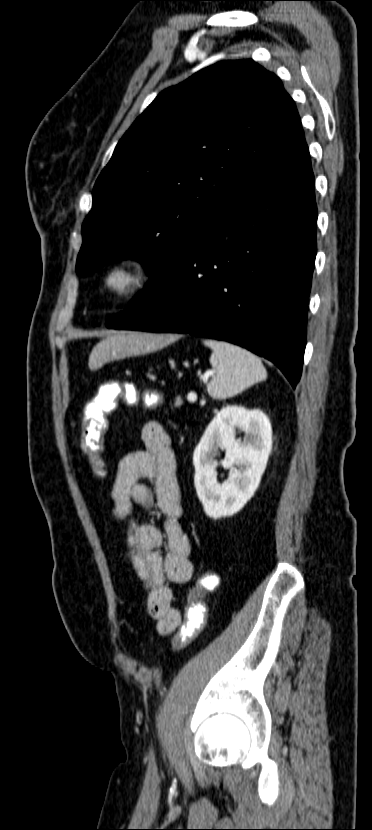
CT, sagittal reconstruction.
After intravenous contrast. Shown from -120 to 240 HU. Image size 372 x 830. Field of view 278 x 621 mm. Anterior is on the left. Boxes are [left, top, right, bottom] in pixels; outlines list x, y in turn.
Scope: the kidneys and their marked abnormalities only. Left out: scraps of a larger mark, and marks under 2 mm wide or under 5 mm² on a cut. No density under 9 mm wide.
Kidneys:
Left kidney tissue: [191, 403, 275, 521].
No lesion is recorded in the left kidney on this cut.